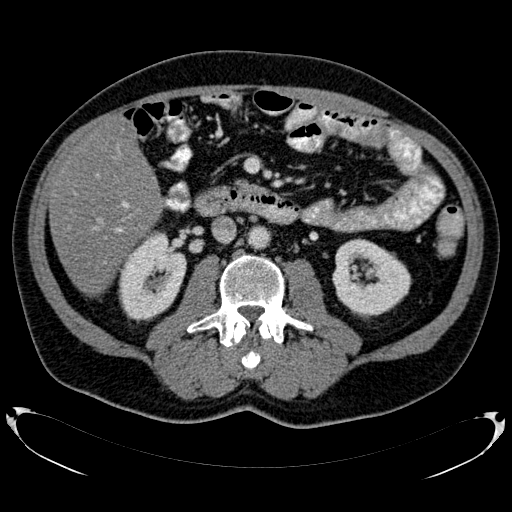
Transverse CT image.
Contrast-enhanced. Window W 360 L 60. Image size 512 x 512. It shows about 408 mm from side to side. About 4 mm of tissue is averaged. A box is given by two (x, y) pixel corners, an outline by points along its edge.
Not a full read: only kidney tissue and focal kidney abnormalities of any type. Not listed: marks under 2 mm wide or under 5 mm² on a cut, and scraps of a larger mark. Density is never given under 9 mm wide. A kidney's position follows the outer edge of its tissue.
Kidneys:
Right kidney tissue: outline (161, 233) (166, 236) (168, 241) (167, 251) (181, 253) (185, 258) (186, 272) (176, 297) (174, 298) (172, 304) (166, 310) (160, 312) (156, 316) (149, 317) (148, 319) (133, 319) (125, 311) (122, 300) (120, 299) (120, 295) (122, 294) (122, 293) (120, 292) (120, 289) (122, 288) (120, 282) (122, 281) (123, 270) (129, 257) (138, 247) (140, 247) (148, 238) (160, 235). Left kidney tissue: outline (354, 240) (365, 240) (383, 248) (390, 255) (392, 255) (402, 262) (409, 272) (409, 293) (396, 306) (384, 312) (383, 314) (358, 314) (357, 312) (350, 310) (347, 306) (344, 305) (340, 301) (338, 295) (336, 294) (336, 288) (333, 281) (333, 274) (336, 269) (336, 253) (338, 252) (339, 248) (345, 243).
No abnormality is recorded in either kidney on this cut.